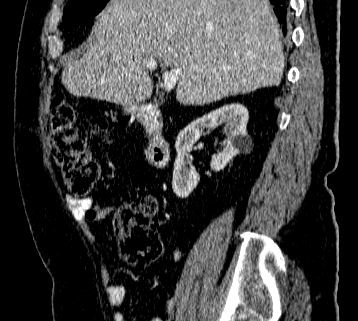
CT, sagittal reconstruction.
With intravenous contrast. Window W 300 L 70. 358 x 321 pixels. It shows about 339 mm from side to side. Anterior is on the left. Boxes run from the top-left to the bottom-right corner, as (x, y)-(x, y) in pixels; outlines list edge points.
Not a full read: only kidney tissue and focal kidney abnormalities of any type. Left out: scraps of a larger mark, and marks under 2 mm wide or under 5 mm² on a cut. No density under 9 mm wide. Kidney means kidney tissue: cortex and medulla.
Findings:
Right kidney tissue: outline (233, 101) (242, 103) (249, 114) (249, 120) (247, 122) (248, 134) (241, 134) (231, 137) (232, 143) (238, 153) (224, 169) (213, 169) (213, 155) (216, 150) (222, 145) (226, 137) (224, 131) (225, 125) (222, 124) (218, 127) (212, 128) (201, 136) (193, 145) (192, 148) (184, 153) (184, 160) (186, 164) (188, 166) (192, 166) (197, 173) (197, 185) (187, 198) (178, 198) (173, 190) (172, 184) (174, 166) (179, 156) (175, 146) (177, 136) (181, 130) (198, 117) (201, 117).
25 mm abnormality of the right kidney, posterior part, at (230, 132)-(255, 156); average density 5 HU, darker than the nearby kidney tissue (about 105 HU).